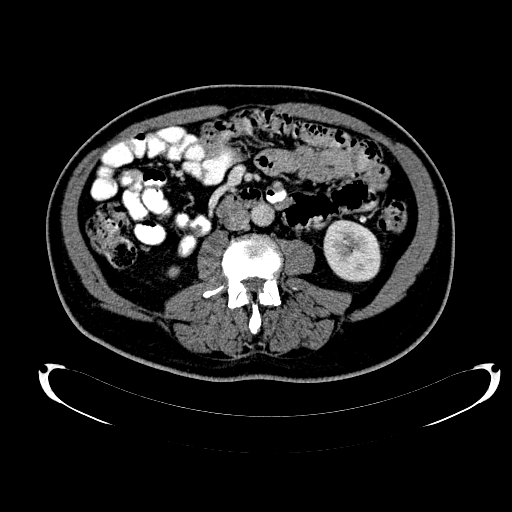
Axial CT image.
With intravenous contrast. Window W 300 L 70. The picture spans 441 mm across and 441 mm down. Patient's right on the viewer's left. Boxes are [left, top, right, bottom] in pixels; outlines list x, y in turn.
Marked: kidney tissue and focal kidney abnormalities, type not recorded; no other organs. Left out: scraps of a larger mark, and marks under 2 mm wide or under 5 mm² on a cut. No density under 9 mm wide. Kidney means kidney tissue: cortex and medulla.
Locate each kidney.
The right renal parenchyma is at [165, 264, 183, 279]. Left kidney tissue: outline [337, 221, 351, 221, 359, 224, 372, 232, 376, 237, 378, 245, 380, 246, 381, 264, 377, 274, 373, 279, 367, 281, 348, 281, 342, 279, 333, 272, 329, 263, 327, 262, 324, 252, 324, 239, 326, 231, 329, 228, 329, 226], cut through its lower third.
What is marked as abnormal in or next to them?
No focal abnormality is marked in either kidney on this image.